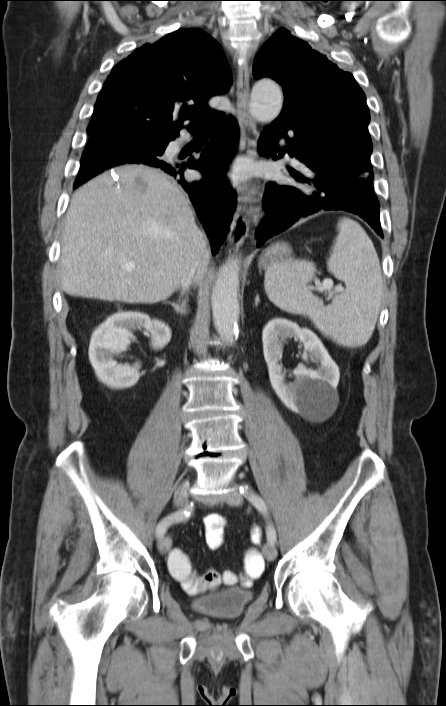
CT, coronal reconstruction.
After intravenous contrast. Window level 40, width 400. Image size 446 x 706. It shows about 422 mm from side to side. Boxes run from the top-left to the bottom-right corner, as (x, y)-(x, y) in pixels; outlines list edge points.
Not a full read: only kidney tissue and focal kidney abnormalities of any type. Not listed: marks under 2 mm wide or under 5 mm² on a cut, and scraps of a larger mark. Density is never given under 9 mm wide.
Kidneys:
Right kidney tissue: outline (121, 311) (142, 312) (149, 315) (153, 320) (160, 320) (166, 323) (170, 328) (171, 337) (169, 342) (164, 347) (154, 348) (152, 344) (152, 337) (143, 331) (137, 330) (133, 333) (131, 337) (120, 342) (119, 344) (123, 347) (116, 355) (117, 359) (122, 363) (128, 362) (132, 364) (138, 364) (140, 376) (138, 382) (132, 387) (115, 389) (105, 385) (98, 378) (89, 357) (89, 346) (91, 337) (96, 328) (111, 315). Left kidney tissue: outline (273, 318) (286, 318) (295, 322) (302, 328) (308, 328) (311, 331) (313, 331) (319, 337) (329, 355) (337, 364) (340, 370) (338, 390) (333, 388) (326, 380) (315, 378) (304, 380) (298, 387) (295, 394) (295, 404) (298, 411) (297, 412) (287, 407) (283, 403) (277, 396) (270, 382) (268, 366) (264, 356) (262, 334) (265, 325).
Focal abnormality of the left kidney, lateral lower pole, 44 mm, outline (309, 378) (327, 380) (337, 390) (338, 393) (338, 406) (334, 414) (321, 424) (309, 422) (299, 415) (295, 405) (295, 392) (299, 384) (303, 380); average density 10 HU, close to water in density, darker than the nearby kidney tissue (about 85 HU).
No focal abnormality is marked in the right kidney on this image.